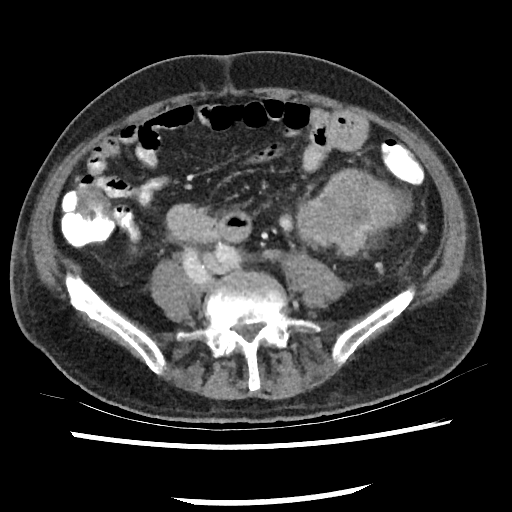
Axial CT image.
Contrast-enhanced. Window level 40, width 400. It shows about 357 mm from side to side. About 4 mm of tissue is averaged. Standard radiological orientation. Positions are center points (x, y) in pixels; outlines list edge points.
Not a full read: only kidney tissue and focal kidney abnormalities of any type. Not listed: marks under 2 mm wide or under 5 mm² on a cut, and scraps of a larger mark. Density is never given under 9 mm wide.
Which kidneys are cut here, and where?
The right kidney is not seen on this cut. On the left, this cut meets only the focal abnormality; it joins the kidney tissue on other slices.
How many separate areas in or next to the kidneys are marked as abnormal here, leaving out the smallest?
One.
8.2 x 5.8 cm focal abnormality of the left kidney, outline (345, 170) (352, 170) (372, 177) (384, 184) (391, 191) (407, 193) (412, 199) (412, 205) (408, 216) (404, 220) (390, 226) (386, 230) (378, 234) (370, 235) (365, 240) (365, 244) (361, 247) (359, 251) (352, 255) (343, 255) (341, 253) (340, 248) (335, 242) (333, 242) (323, 247) (316, 247) (304, 237) (298, 231) (297, 228) (297, 216) (299, 210) (303, 206) (308, 204) (334, 177); about 70 HU inside.